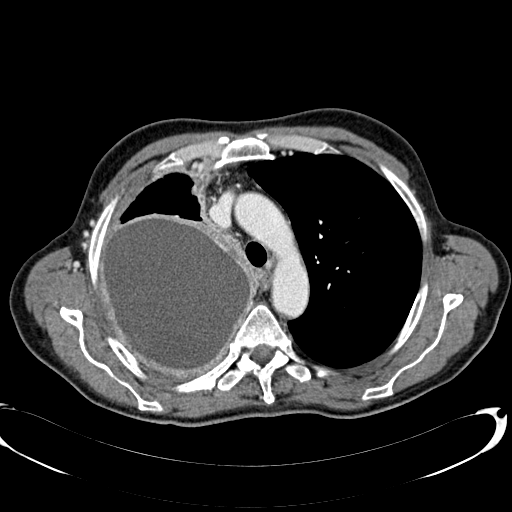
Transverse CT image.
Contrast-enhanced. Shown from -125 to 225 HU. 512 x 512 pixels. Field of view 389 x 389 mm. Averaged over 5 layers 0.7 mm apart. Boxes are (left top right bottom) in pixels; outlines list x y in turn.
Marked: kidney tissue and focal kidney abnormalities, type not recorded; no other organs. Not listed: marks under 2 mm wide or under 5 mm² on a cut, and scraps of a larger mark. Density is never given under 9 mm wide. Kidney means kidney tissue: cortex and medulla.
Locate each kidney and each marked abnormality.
This slice is roughly 21 cm above the level of the kidney and shows no kidney.